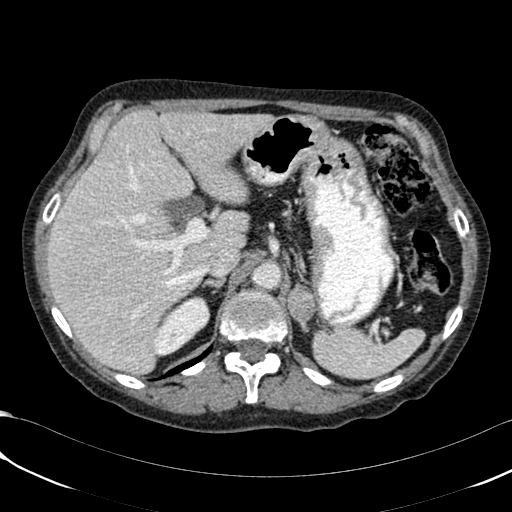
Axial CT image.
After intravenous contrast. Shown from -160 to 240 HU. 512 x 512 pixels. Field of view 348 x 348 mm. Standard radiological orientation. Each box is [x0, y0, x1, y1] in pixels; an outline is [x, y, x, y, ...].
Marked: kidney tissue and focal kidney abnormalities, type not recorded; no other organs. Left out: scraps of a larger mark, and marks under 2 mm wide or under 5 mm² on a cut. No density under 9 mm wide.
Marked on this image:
Right kidney [152, 296, 210, 356], cut through its upper pole. No left kidney on this image.
No focal abnormality is marked in the right kidney on this image.